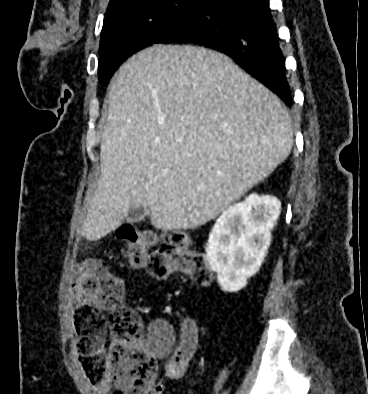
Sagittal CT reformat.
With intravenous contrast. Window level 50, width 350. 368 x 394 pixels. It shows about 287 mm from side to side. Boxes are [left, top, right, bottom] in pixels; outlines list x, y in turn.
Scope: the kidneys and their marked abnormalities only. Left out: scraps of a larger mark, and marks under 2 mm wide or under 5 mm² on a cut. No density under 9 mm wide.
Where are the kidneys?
Right kidney tissue: outline [249, 195, 271, 195, 278, 199, 282, 205, 280, 209, 279, 218, 271, 235, 270, 246, 266, 253, 265, 259, 261, 263, 257, 273, 252, 276, 245, 284, 245, 286, 240, 288, 238, 291, 226, 291, 221, 287, 216, 274, 208, 267, 206, 260, 208, 239, 210, 237, 212, 228, 217, 218, 222, 212, 228, 209, 230, 206, 243, 200].
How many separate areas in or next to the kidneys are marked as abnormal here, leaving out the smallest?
None.
The right kidney shows no marked abnormality here.